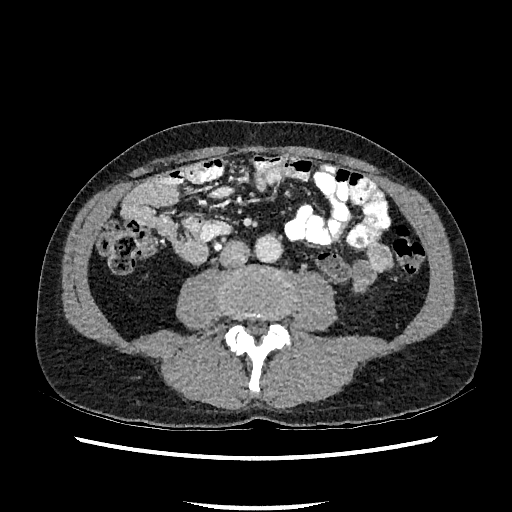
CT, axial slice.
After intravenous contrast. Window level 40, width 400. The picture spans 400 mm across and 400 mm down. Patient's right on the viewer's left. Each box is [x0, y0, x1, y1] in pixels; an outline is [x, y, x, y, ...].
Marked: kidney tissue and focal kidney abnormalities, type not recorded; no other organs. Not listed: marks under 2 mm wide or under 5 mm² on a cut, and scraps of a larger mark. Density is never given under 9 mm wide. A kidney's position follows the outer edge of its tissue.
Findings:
The slice lies below the level of the kidneys, by less than 3 cm; no kidney tissue is cut.